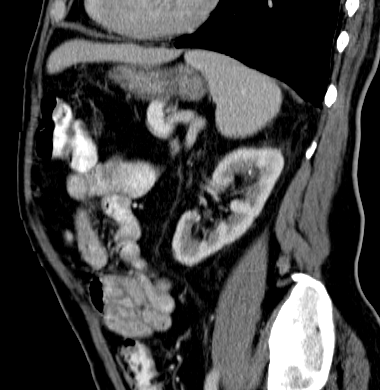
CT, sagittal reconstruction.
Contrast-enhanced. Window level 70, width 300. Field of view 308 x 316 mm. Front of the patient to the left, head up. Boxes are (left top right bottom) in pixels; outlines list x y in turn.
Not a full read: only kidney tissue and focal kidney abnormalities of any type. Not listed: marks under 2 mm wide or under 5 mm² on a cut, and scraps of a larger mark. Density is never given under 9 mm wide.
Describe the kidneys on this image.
Left kidney tissue: outline (243 146 255 148 272 146 275 148 279 148 283 152 284 168 276 181 273 190 270 192 261 212 255 218 252 225 243 235 230 245 225 246 221 250 212 254 192 267 181 265 173 255 172 245 174 234 177 230 178 222 183 214 186 211 191 210 200 220 199 224 194 227 192 234 197 239 200 240 207 236 220 221 227 219 231 214 231 203 233 200 240 200 256 182 258 177 256 173 254 176 246 174 237 174 234 178 232 185 212 184 212 176 218 163 227 154).
No focal abnormality is marked in the left kidney on this image.